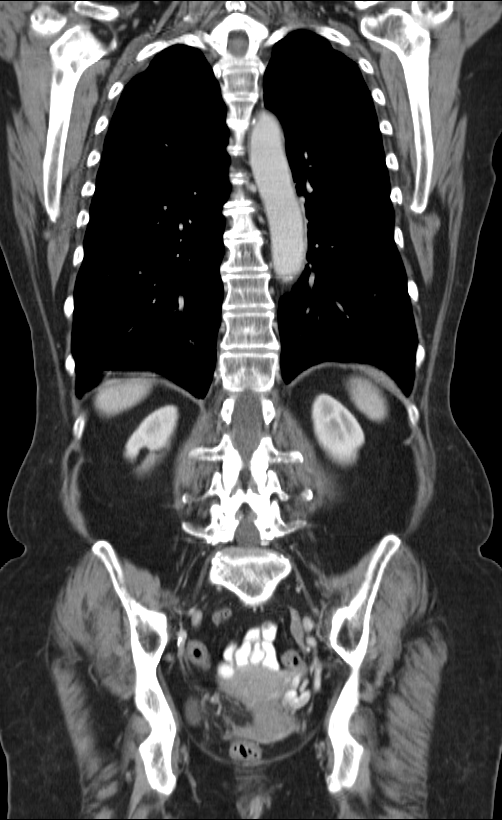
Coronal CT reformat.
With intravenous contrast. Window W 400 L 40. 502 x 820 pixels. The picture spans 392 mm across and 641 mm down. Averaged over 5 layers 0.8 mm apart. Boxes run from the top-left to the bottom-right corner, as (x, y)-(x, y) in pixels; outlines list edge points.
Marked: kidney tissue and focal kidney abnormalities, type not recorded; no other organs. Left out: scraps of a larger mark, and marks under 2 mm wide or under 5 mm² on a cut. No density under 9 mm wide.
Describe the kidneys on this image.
Right kidney (124, 404)-(180, 471). Left kidney tissue: (310, 392)-(366, 465).
No focal abnormality is marked in either kidney on this image.